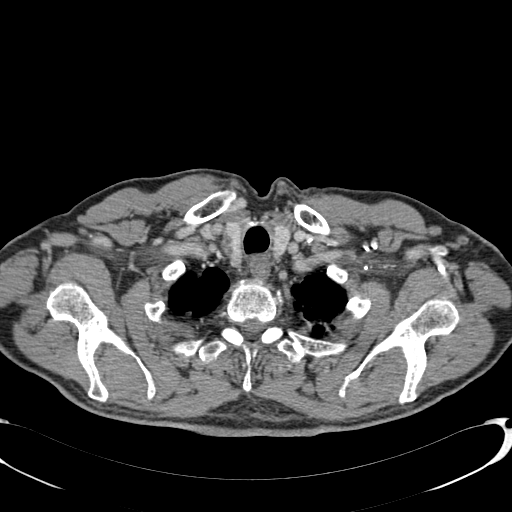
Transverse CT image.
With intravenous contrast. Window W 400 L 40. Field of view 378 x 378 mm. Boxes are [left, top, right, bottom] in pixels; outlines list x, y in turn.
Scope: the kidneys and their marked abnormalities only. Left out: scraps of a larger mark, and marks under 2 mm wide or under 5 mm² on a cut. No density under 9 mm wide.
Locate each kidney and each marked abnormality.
This slice is about 30 cm above the level of the kidneys and shows no kidney.